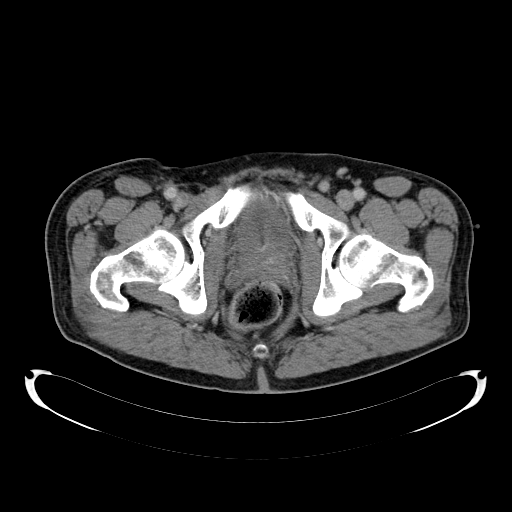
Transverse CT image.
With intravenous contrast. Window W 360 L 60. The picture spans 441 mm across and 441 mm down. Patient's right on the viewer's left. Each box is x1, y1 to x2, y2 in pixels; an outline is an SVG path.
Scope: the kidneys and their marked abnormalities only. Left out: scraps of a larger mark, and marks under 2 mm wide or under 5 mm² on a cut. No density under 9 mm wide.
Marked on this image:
No kidney is on this slice, which lies roughly 16 cm below the level of the kidneys.